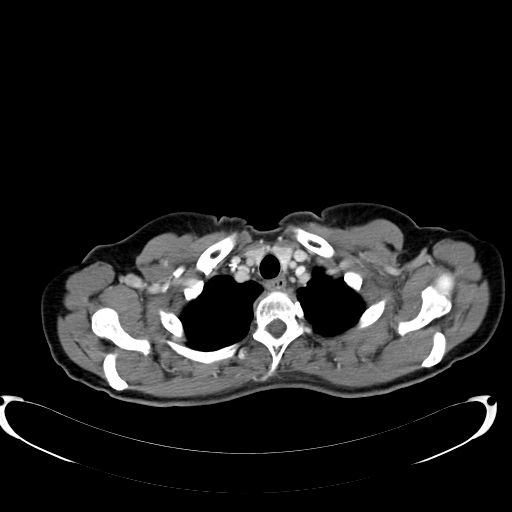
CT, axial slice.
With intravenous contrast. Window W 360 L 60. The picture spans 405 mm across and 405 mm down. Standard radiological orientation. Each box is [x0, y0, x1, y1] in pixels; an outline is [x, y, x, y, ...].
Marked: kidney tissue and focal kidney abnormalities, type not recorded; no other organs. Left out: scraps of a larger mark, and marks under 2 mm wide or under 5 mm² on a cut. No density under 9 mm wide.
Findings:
This slice is roughly 25 cm above the level of the kidney and shows no kidney.